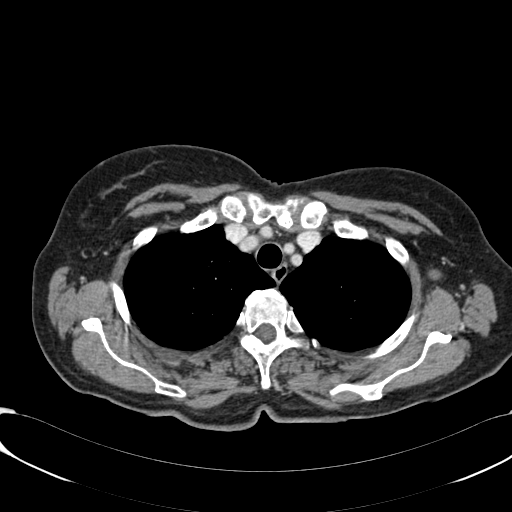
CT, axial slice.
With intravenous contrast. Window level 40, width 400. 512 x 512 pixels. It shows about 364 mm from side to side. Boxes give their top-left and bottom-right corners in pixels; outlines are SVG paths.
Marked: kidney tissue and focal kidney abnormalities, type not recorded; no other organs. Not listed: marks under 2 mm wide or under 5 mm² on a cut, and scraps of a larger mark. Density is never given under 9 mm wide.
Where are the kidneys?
No kidney is on this slice, which lies about 24 cm above the level of the kidneys.
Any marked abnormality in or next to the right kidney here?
No.
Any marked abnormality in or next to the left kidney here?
No.